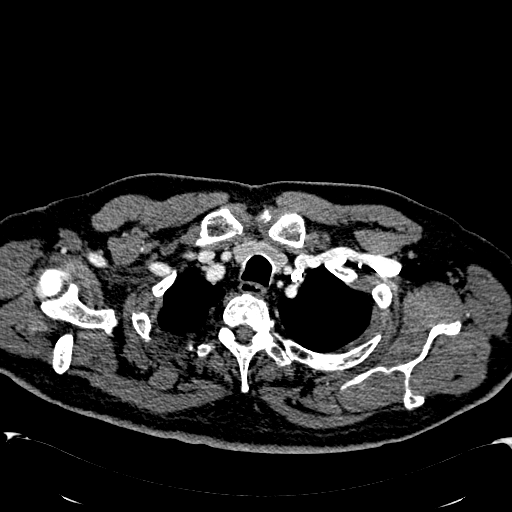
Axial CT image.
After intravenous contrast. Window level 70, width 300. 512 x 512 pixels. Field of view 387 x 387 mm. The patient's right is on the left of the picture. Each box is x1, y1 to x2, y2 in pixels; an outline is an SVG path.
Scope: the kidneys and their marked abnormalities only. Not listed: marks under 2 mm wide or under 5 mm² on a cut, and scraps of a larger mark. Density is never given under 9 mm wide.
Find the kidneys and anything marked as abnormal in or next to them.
No kidney is on this slice, which lies about 24 cm above the level of the kidneys.